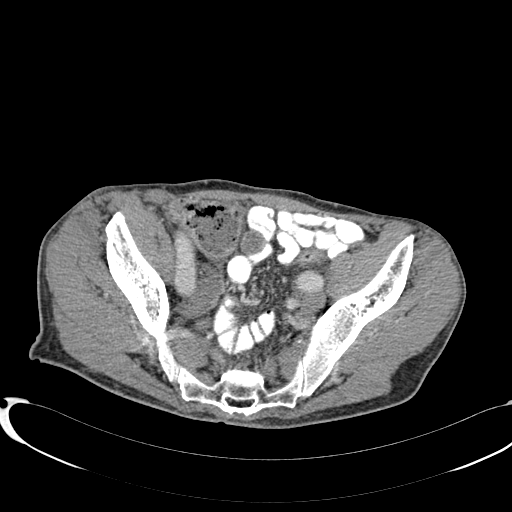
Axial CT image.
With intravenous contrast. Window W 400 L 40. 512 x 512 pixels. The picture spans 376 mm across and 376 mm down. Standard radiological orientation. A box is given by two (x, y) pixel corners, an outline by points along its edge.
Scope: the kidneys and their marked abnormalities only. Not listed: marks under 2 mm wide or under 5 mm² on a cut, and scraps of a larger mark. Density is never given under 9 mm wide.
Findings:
This slice is about 13 cm below the level of the kidneys and shows no kidney.